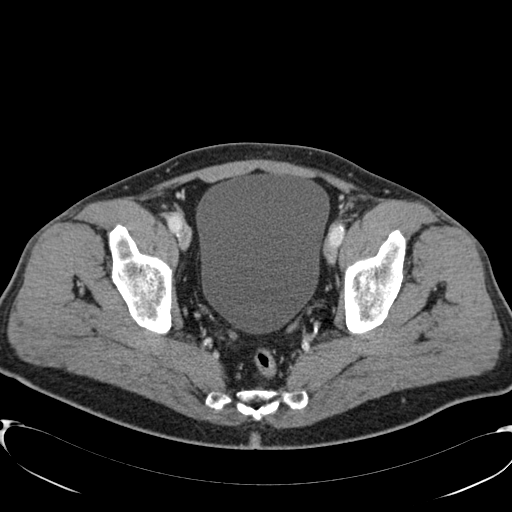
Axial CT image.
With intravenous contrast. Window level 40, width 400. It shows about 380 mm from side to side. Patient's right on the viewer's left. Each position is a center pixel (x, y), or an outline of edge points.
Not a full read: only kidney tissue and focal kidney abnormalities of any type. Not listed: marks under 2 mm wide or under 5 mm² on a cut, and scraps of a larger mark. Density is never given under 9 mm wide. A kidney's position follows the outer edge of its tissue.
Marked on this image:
The slice lies below the level of the kidney, by about 15 cm; no kidney tissue is cut.